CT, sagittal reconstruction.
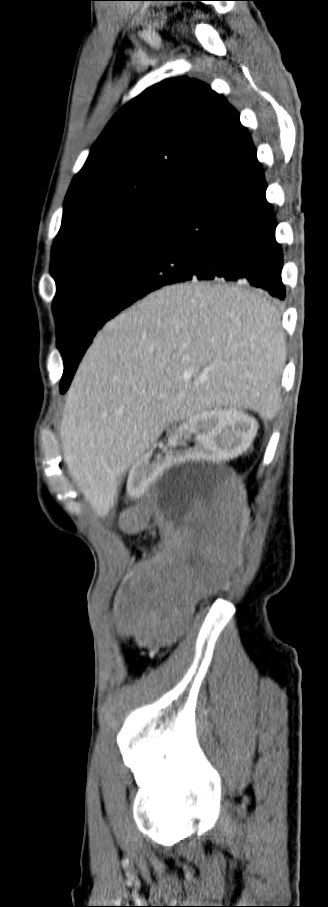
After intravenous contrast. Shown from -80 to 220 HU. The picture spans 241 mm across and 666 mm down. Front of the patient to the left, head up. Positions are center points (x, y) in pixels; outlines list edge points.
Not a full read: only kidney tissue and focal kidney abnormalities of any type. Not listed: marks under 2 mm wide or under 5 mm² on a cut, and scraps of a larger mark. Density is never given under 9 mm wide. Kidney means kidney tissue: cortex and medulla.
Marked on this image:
Right kidney tissue: outline (227, 408) (235, 408) (248, 414) (256, 422) (256, 434) (245, 453) (232, 460) (226, 460) (219, 463) (185, 463) (180, 467) (170, 470) (161, 480) (152, 486) (151, 490) (145, 494) (146, 496) (141, 498) (133, 498) (127, 495) (128, 474) (133, 463) (133, 460) (149, 449) (152, 450) (153, 458) (161, 451) (167, 441) (167, 429) (170, 425) (184, 423) (190, 417) (201, 411) (208, 411) (214, 409) (222, 410).
No lesion is recorded in the right kidney on this cut.